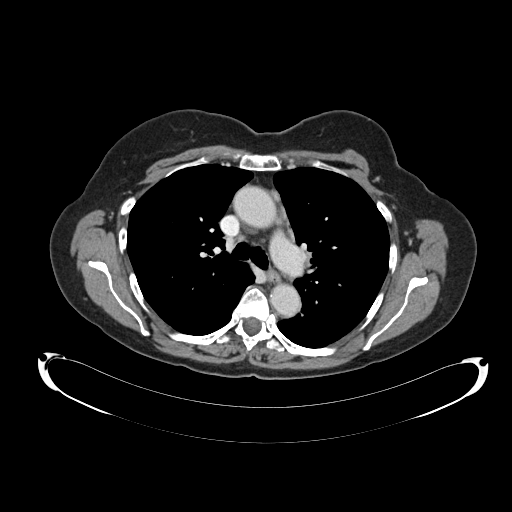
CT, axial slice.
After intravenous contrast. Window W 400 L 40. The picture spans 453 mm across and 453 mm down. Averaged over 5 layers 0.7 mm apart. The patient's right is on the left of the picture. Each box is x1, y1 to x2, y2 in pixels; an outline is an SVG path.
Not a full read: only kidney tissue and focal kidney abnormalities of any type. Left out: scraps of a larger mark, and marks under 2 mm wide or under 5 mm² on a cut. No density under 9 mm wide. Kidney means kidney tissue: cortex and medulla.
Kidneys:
No kidney is on this slice, which lies about 18 cm above the level of the kidneys.